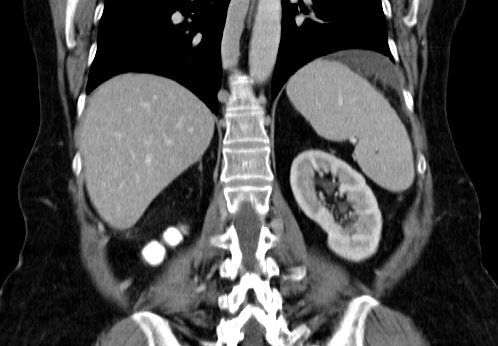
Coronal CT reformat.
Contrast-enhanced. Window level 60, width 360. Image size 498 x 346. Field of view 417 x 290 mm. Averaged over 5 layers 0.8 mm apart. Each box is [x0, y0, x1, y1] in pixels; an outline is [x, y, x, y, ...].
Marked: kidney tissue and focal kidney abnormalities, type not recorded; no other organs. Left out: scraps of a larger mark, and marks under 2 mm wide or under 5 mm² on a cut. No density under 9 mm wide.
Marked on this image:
The right kidney is absent. Left kidney tissue: [288, 147, 384, 263].
Marked area at the sinus of the left kidney, at point (329, 190); like every area marked in the sinus, possibly part of the collecting system rather than a lesion; drawn on only a few slices. Marked area at the sinus of the left kidney, at [335, 201, 348, 212]; seen only at its margin on this cut. Area marked in the left renal sinus, at [339, 220, 352, 228].